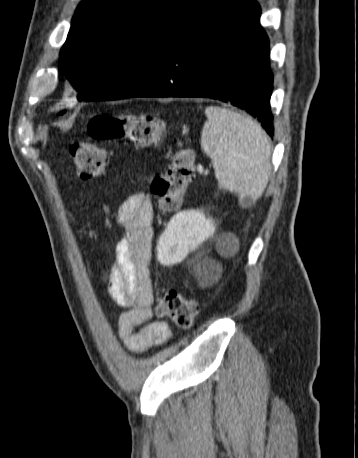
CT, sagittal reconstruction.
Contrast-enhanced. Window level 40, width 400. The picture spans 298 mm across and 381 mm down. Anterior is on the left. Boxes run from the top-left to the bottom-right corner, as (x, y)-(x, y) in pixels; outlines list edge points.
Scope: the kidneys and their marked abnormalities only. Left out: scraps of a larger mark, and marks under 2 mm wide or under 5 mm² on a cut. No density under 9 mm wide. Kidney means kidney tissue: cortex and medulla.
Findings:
Left kidney tissue: outline (184, 211) (202, 211) (210, 220) (214, 233) (198, 247) (189, 252) (179, 263) (175, 265) (162, 265) (157, 252) (157, 242) (171, 220).
| Finding and side | Description | Size on this cut | Attenuation | Position |
|---|---|---|---|---|
| focal abnormality, left kidney | posterior part | 2.8 x 2.6 cm | average density 0 HU, close to water in density | (191, 257)-(222, 289) |
| focal abnormality, left kidney | - | 2.5 x 2.2 cm | average density 10 HU, close to water in density, lower than the kidney tissue beside it (about 125 HU) | (209, 232)-(241, 259) |